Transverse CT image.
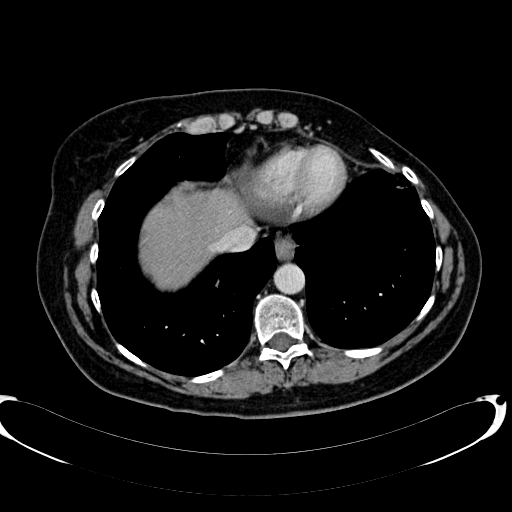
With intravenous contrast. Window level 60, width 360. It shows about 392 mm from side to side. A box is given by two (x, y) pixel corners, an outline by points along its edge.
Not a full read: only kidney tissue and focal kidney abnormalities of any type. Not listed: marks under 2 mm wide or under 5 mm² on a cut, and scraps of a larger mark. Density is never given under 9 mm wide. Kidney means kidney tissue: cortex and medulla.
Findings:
No kidney is on this slice, which lies roughly 5 cm above the level of the kidneys.